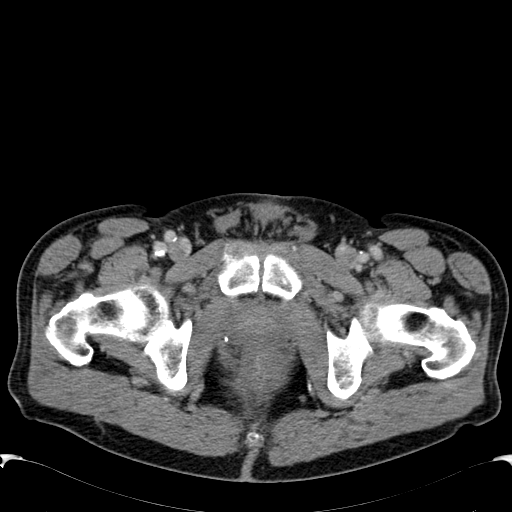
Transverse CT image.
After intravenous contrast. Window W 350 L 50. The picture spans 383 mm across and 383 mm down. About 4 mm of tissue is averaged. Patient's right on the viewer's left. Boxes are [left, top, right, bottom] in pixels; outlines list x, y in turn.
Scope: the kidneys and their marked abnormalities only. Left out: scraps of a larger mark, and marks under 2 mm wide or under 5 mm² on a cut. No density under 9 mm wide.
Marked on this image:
This slice is roughly 20 cm below the level of the kidneys and shows no kidney.